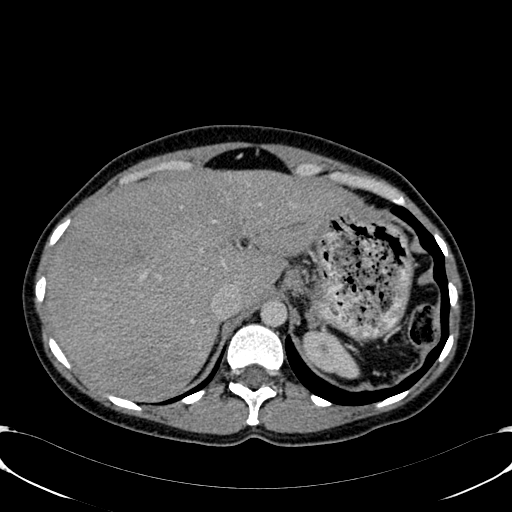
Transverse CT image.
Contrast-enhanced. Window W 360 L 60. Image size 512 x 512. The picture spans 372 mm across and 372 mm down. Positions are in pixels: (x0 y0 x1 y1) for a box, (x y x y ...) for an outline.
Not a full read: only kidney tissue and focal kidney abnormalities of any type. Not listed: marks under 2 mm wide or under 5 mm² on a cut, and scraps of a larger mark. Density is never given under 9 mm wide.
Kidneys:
No right kidney on this image. Left kidney tissue: (301 329 363 380); the slice crosses its upper pole.
No focal abnormality is marked in the left kidney on this image.